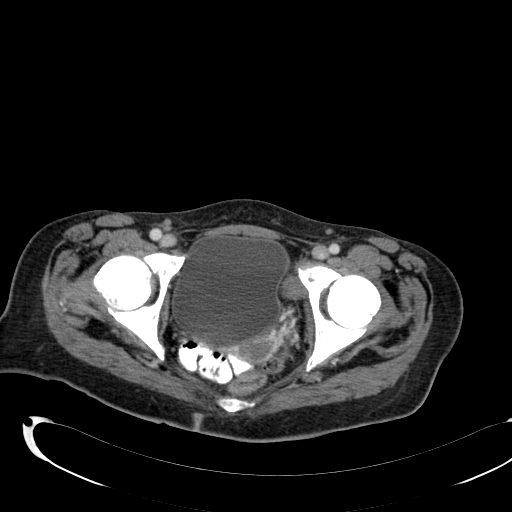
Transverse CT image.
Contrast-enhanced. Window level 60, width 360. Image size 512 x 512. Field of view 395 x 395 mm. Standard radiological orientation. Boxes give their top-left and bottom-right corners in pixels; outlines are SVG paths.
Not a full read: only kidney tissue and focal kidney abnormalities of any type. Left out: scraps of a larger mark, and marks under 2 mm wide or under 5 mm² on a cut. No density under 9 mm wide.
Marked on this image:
The slice lies below the level of the kidneys, by roughly 14 cm; no kidney tissue is cut.